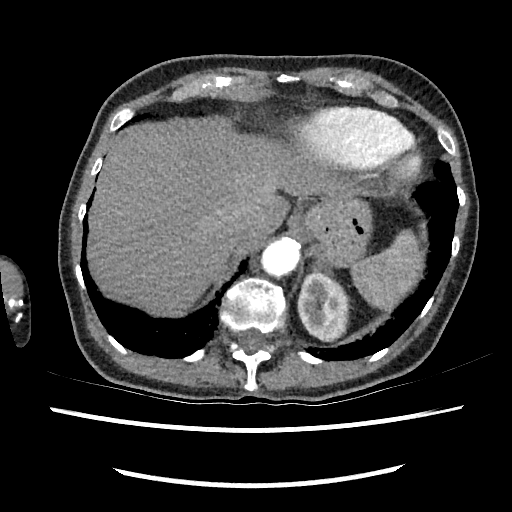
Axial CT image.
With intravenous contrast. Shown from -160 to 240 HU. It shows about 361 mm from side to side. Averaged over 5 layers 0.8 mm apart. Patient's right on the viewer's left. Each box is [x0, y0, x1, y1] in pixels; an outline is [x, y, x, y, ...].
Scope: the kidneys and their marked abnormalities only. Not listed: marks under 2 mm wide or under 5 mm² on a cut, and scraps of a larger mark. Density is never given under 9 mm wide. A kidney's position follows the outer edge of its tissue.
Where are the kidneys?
No right kidney on this image. Left kidney tissue: outline [311, 274, 322, 274, 330, 278, 342, 288, 346, 295, 348, 305, 347, 327, 338, 338, 330, 340, 320, 339, 308, 331, 301, 321, 298, 311, 299, 295, 302, 289, 303, 282, 306, 277], at the level of its upper third.
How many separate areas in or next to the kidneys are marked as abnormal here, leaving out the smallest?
None.
No focal abnormality is marked in the left kidney on this image.